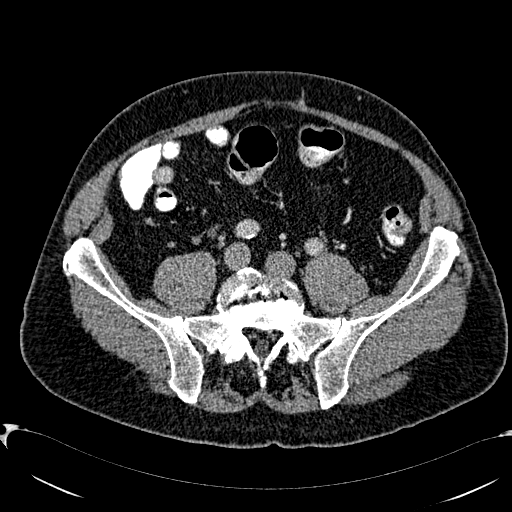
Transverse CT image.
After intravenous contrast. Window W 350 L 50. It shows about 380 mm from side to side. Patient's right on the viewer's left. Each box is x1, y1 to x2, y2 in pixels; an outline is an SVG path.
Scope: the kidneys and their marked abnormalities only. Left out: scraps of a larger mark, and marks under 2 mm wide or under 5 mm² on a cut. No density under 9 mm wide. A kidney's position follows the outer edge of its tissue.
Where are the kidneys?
The slice lies below the level of the kidney, by about 7 cm; no kidney tissue is cut.
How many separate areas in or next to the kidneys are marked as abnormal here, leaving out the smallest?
None.